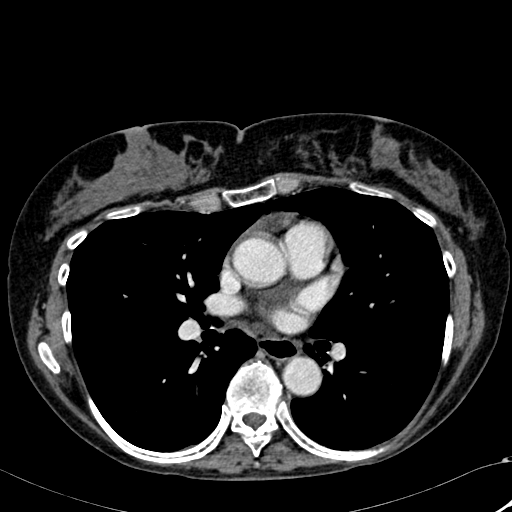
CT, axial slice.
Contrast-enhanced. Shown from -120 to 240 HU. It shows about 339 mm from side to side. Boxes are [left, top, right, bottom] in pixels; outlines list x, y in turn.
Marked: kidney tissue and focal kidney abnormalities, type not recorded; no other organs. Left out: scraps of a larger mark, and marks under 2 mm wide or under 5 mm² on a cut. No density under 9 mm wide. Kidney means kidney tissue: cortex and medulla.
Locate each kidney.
The slice lies above the level of the kidney, by about 12 cm; no kidney tissue is cut.
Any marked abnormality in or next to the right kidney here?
No.
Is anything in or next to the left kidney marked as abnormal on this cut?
No.